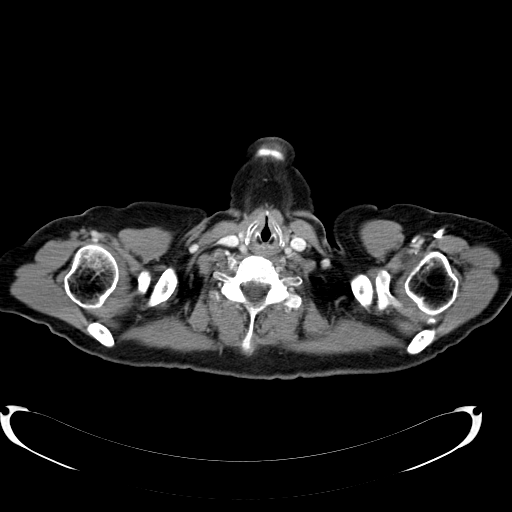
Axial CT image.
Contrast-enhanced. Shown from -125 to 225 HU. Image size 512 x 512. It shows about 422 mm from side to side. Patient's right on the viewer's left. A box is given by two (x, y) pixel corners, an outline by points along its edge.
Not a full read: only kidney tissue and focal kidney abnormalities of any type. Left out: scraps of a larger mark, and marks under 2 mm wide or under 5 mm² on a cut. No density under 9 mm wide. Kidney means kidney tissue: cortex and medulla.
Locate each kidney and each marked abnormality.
This slice is roughly 24 cm above the level of the kidneys and shows no kidney.